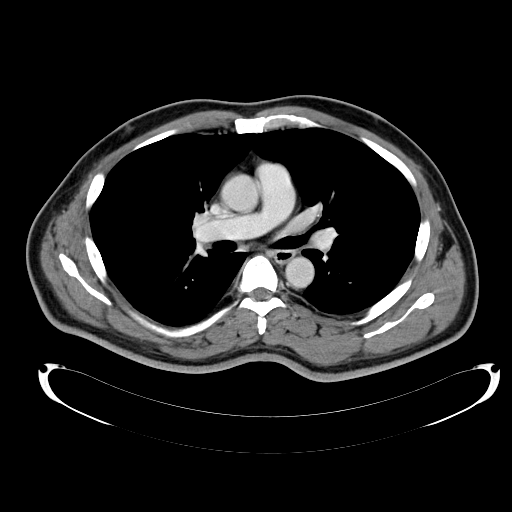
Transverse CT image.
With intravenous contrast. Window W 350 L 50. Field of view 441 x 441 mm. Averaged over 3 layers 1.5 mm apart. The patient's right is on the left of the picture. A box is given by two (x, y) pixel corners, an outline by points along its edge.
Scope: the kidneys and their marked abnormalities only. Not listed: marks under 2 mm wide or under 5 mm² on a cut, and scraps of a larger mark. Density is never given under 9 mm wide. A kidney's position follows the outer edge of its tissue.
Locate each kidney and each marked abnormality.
No kidney is on this slice, which lies roughly 13 cm above the level of the kidneys.